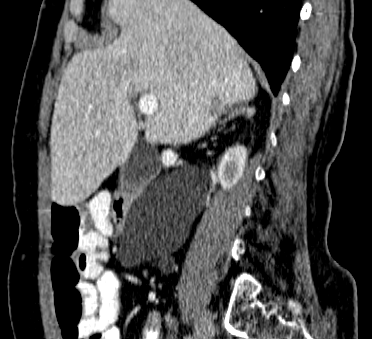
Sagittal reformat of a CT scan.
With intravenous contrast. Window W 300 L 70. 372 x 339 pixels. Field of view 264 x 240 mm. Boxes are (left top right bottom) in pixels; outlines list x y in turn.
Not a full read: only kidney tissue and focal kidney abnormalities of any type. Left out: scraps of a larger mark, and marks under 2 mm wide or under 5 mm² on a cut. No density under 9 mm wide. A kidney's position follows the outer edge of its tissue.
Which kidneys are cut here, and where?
Right kidney (213 144 250 190).
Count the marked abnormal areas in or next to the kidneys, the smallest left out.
None.
The right kidney shows no marked focal lesion here.